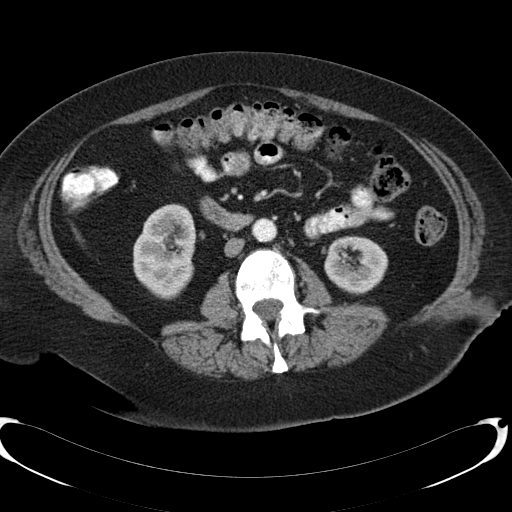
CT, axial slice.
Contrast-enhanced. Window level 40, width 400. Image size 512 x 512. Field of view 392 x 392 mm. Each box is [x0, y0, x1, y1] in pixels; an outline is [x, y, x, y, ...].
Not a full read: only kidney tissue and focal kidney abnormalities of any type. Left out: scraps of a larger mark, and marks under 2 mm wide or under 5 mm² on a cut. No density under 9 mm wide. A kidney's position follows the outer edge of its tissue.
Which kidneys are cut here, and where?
Right kidney tissue: [130, 203, 197, 301]. Left kidney [323, 235, 389, 296], at the level of its lower pole.
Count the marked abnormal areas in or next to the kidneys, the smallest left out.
None.
No focal abnormality is marked in either kidney on this image.